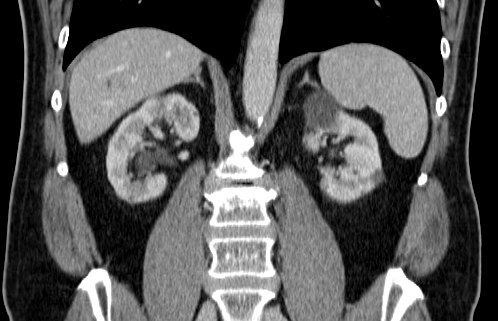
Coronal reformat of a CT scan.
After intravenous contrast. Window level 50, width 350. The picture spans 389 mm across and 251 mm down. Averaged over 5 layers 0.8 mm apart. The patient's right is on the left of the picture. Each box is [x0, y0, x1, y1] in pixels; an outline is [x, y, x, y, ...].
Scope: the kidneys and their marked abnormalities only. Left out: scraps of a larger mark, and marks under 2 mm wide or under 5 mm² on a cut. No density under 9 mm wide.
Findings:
Right kidney tissue: outline [172, 94, 179, 94, 183, 96, 194, 106, 196, 110, 194, 115, 200, 119, 199, 130, 196, 136, 189, 141, 185, 141, 178, 136, 175, 127, 172, 124, 165, 121, 154, 122, 144, 131, 136, 149, 128, 155, 128, 173, 130, 175, 134, 175, 133, 180, 130, 181, 135, 182, 138, 180, 143, 180, 146, 177, 152, 175, 162, 175, 165, 179, 165, 188, 159, 195, 150, 200, 144, 202, 130, 202, 119, 196, 108, 178, 106, 171, 106, 157, 108, 153, 109, 142, 122, 121, 138, 109, 147, 99, 156, 96, 168, 96]. Left kidney tissue: outline [341, 108, 344, 108, 349, 113, 363, 121, 372, 131, 378, 144, 378, 150, 380, 152, 381, 163, 383, 167, 383, 170, 375, 170, 369, 176, 369, 178, 371, 179, 374, 187, 371, 191, 357, 200, 345, 204, 332, 199, 323, 189, 322, 185, 324, 173, 337, 174, 341, 172, 346, 160, 345, 147, 351, 143, 351, 140, 346, 137, 338, 137, 329, 133, 325, 133, 317, 151, 314, 152, 310, 150, 306, 144, 307, 136, 309, 133, 309, 127, 314, 129, 319, 129, 332, 125, 338, 119].
- Abnormality of the right kidney, 1.6 x 1.5 cm, at [133, 150, 155, 170]; about 5 HU inside, close to water in density, lower than the kidney tissue beside it (about 80 HU).
- Abnormality of the right kidney, medial upper third, 0.5 x 0.4 cm, at [192, 111, 201, 118].
- Abnormality of the left kidney, medial upper third, 3.2 x 3.0 cm, at [301, 88, 341, 130]; attenuation near 0 HU, close to water in density, darker than the nearby kidney tissue (about 75 HU).
- The left kidney has an abnormality of 0.5 x 0.5 cm, at [351, 168, 360, 176].
- The left kidney has an abnormality of 1.4 x 1.2 cm, lateral part, at [368, 168, 386, 187]; attenuation near 25 HU, hypodense to the adjacent parenchyma (120 HU).